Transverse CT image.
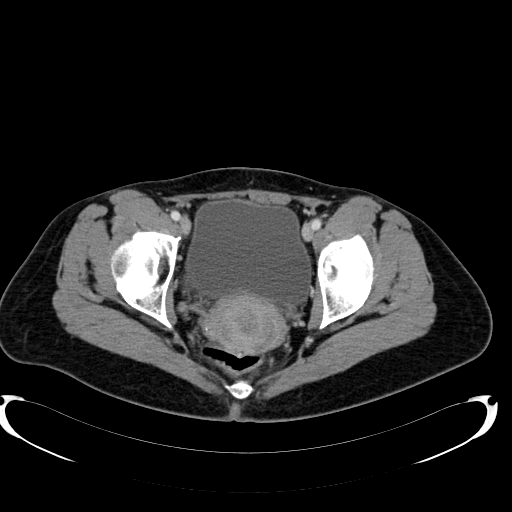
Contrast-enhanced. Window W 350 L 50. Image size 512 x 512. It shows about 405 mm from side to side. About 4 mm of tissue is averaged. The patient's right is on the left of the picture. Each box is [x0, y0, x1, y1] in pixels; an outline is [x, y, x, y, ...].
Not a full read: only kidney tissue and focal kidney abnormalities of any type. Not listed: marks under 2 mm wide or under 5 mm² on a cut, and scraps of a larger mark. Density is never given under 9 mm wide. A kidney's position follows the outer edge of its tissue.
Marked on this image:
The slice lies below the level of the kidney, by about 16 cm; no kidney tissue is cut.